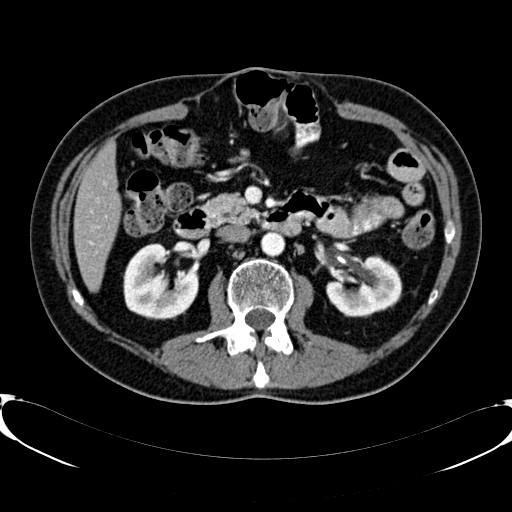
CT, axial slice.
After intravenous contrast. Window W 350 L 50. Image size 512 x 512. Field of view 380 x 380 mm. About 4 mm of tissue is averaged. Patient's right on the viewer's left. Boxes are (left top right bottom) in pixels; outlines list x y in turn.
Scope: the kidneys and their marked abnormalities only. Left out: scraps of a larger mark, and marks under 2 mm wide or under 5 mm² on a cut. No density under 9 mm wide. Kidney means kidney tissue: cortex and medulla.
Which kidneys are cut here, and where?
Right kidney tissue: (122 242 200 320), cut through its middle third. The left renal parenchyma is at (324 254 404 319), cut through its middle third.
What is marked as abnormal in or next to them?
No focal lesion is recorded in either kidney on this cut.